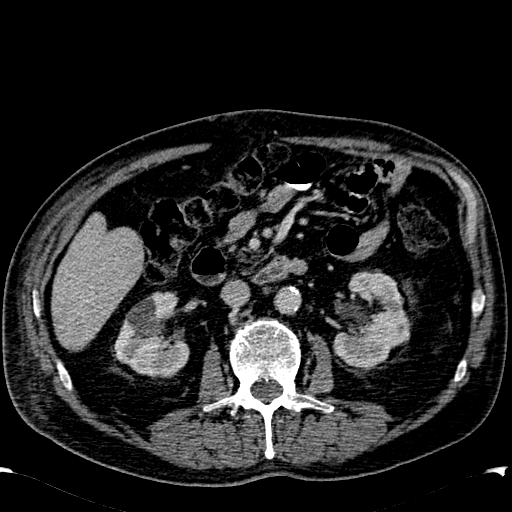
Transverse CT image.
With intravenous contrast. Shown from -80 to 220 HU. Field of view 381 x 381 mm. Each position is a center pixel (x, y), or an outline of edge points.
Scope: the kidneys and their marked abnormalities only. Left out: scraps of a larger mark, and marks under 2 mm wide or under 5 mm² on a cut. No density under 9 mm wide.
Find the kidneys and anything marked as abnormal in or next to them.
Right kidney tissue: outline (169, 291) (175, 294) (177, 298) (177, 304) (173, 310) (173, 313) (157, 324) (156, 344) (161, 349) (162, 349) (176, 342) (183, 342) (189, 348) (189, 359) (186, 366) (173, 377) (167, 378) (143, 375) (132, 369) (129, 365) (122, 364) (119, 362) (118, 357) (116, 355) (115, 341) (120, 332) (120, 328) (123, 325) (123, 322) (127, 318) (132, 326) (149, 325) (152, 321) (153, 315) (156, 310) (154, 302) (149, 297) (154, 294) (159, 294), cut through its mid portion. Left kidney tissue: outline (359, 272) (379, 273) (387, 275) (395, 281) (397, 289) (403, 298) (403, 307) (407, 314) (410, 330) (410, 337) (407, 340) (403, 341) (405, 342) (404, 344) (392, 349) (387, 358) (383, 362) (376, 365) (373, 368) (368, 369) (354, 368) (348, 365) (334, 351) (333, 348) (333, 340) (340, 333) (347, 332) (358, 337) (361, 337) (364, 333) (364, 330) (375, 321) (375, 314) (383, 310) (384, 307) (382, 305) (382, 301) (376, 295) (368, 293) (351, 292) (351, 278).
2.5 x 1.8 cm focal lesion of the right kidney, anterior part, at center (141, 312); attenuation near 20 HU, darker than the nearby kidney tissue (about 100 HU).
Focal lesion of the left kidney, at center (406, 341); seen only at its margin on this cut.